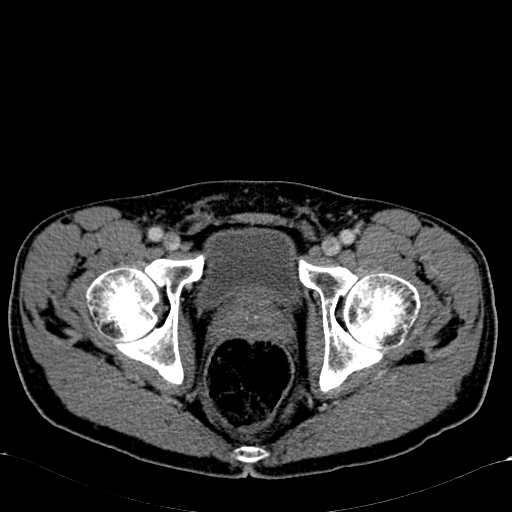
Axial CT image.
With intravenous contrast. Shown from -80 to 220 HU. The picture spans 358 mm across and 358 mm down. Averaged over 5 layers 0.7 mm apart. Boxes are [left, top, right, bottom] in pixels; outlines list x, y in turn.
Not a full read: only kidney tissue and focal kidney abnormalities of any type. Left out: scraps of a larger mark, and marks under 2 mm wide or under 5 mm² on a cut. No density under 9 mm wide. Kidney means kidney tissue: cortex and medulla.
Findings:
This slice is about 17 cm below the level of the kidney and shows no kidney.